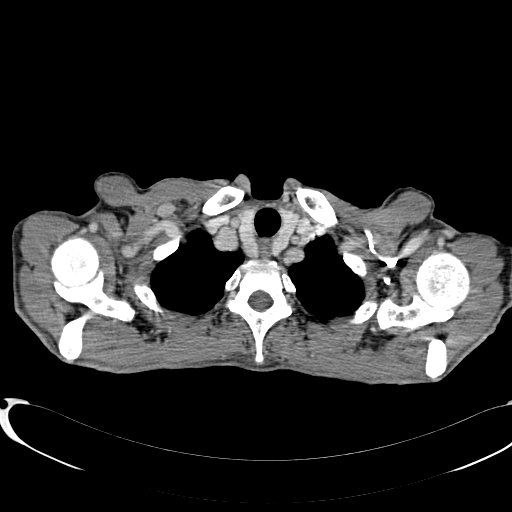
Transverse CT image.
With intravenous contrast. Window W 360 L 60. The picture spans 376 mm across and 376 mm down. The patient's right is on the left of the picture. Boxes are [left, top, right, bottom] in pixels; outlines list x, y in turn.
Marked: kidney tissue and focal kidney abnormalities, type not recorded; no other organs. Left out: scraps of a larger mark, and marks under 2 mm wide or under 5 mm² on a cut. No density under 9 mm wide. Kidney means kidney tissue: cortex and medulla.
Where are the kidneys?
This slice is about 25 cm above the level of the kidneys and shows no kidney.
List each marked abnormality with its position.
None.